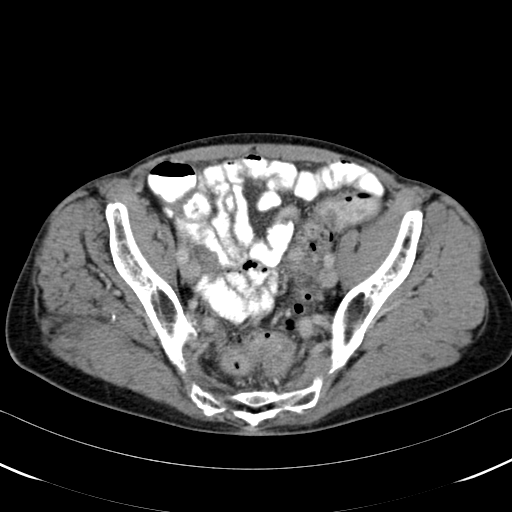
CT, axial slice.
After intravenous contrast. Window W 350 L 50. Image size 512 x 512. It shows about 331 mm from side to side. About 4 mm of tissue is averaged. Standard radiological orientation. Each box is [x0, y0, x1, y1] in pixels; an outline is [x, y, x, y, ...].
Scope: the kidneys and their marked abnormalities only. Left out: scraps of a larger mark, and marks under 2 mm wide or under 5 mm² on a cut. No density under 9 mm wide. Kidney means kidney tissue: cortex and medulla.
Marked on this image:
No kidney is on this slice, which lies about 5 cm below the level of the kidneys.